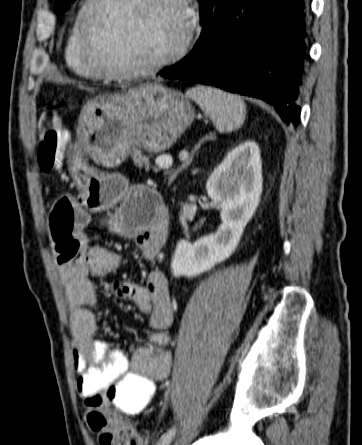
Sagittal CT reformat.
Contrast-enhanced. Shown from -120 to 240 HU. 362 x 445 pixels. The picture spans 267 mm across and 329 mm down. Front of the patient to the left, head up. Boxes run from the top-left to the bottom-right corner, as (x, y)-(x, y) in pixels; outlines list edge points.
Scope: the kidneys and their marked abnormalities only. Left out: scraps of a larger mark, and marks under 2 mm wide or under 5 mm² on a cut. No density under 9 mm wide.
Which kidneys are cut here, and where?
Left kidney tissue: outline (245, 140) (252, 140) (256, 142) (260, 150) (263, 186) (261, 188) (259, 205) (256, 208) (255, 213) (246, 225) (237, 247) (226, 260) (223, 260) (216, 264) (213, 268) (207, 272) (202, 272) (198, 276) (175, 276) (172, 272) (171, 264) (177, 244) (180, 240) (191, 240) (194, 242) (202, 236) (207, 236) (215, 232) (221, 224) (221, 213) (217, 205) (211, 201) (206, 191) (207, 179) (215, 167) (223, 160) (228, 152).
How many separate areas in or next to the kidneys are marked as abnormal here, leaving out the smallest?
None.
The left kidney shows no marked focal abnormality here.